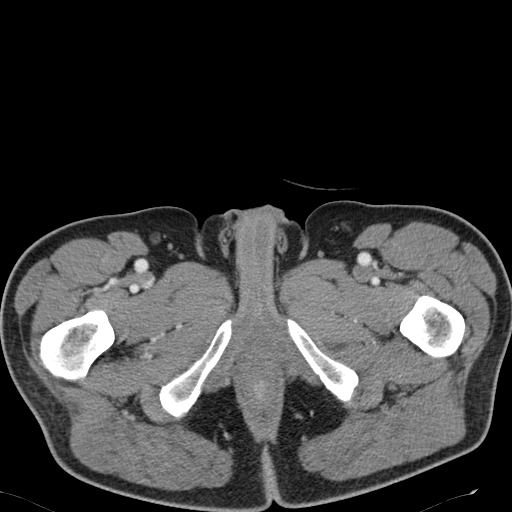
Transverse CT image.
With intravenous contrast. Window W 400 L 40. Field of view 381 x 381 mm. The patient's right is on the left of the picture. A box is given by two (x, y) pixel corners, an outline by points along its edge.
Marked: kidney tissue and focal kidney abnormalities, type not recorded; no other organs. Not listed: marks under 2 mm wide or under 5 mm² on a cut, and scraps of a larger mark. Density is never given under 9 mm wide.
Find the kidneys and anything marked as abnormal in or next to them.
No kidney is on this slice, which lies roughly 26 cm below the level of the kidneys.